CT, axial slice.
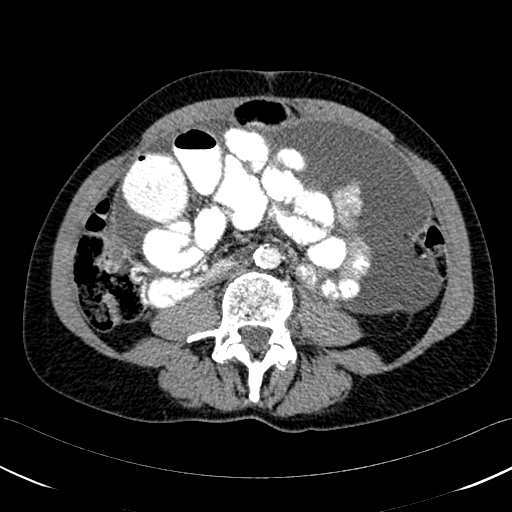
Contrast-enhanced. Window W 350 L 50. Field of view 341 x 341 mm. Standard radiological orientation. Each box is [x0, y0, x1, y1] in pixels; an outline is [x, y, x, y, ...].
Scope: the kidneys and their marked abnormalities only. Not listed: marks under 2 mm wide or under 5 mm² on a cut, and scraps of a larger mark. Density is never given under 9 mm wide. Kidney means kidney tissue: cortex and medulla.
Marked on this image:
This slice is less than 3 cm below the level of the kidneys and shows no kidney.